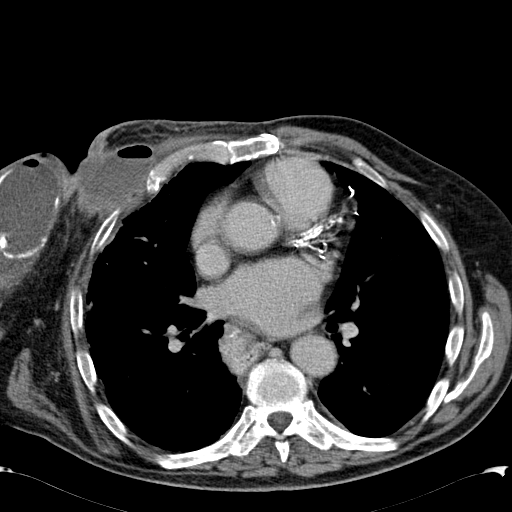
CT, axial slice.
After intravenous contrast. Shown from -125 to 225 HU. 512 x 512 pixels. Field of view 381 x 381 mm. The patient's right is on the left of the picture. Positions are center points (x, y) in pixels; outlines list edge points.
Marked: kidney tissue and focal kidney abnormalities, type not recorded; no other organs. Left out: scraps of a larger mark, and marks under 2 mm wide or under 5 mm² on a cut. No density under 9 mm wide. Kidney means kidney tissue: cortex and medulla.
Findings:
The slice lies above the level of the kidneys, by roughly 12 cm; no kidney tissue is cut.